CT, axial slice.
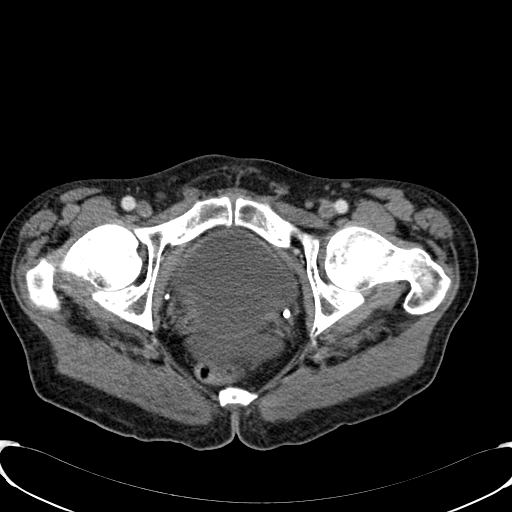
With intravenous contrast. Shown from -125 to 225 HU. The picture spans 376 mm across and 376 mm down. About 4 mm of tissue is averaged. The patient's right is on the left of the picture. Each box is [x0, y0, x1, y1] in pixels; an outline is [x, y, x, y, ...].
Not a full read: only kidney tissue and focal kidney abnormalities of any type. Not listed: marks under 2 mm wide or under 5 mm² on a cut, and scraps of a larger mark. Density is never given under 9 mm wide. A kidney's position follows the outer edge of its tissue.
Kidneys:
The slice lies below the level of the kidneys, by roughly 17 cm; no kidney tissue is cut.